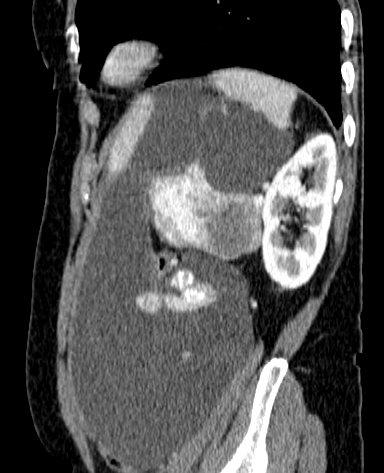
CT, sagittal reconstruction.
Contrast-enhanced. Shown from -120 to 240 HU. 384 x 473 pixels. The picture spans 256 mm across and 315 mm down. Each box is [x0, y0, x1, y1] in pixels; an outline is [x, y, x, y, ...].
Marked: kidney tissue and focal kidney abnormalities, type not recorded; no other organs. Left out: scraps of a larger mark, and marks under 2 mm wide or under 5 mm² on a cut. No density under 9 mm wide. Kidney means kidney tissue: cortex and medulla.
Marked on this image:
Left kidney tissue: outline [316, 135, 329, 135, 336, 145, 337, 153, 337, 171, 332, 195, 333, 209, 329, 231, 327, 234, 327, 243, 325, 245, 325, 250, 322, 254, 321, 261, 316, 267, 310, 279, 298, 288, 282, 288, 274, 279, 271, 279, 264, 264, 264, 256, 262, 252, 262, 236, 265, 229, 265, 224, 263, 221, 262, 209, 266, 194, 276, 174, 280, 170, 280, 167, 287, 162, 289, 158, 297, 152, 298, 149].
No focal abnormality is marked in the left kidney on this image.